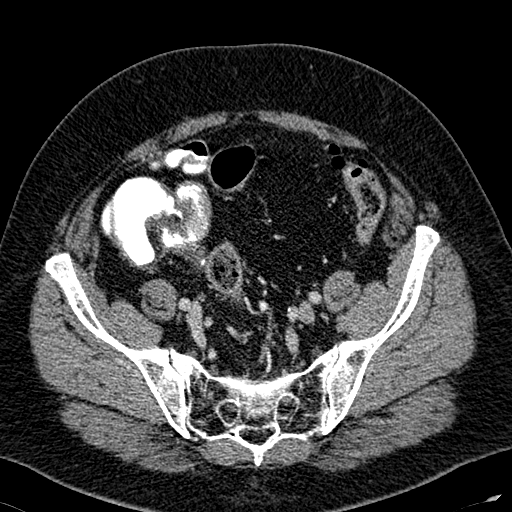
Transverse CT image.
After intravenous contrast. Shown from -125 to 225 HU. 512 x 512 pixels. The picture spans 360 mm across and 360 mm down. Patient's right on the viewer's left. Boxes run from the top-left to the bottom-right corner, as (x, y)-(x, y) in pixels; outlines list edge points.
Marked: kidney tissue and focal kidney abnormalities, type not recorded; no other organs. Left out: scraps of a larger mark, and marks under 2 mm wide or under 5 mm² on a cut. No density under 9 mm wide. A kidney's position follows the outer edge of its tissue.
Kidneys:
This slice is roughly 10 cm below the level of the kidneys and shows no kidney.